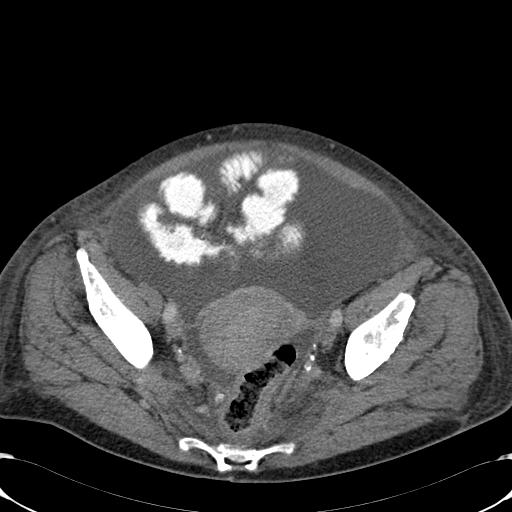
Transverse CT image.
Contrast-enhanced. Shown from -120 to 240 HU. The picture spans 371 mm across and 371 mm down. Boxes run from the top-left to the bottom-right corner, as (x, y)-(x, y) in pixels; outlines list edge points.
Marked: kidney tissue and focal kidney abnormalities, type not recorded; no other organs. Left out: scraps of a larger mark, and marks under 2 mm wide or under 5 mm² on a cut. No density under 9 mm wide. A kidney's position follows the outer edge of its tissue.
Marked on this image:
The slice lies below the level of the kidneys, by about 10 cm; no kidney tissue is cut.